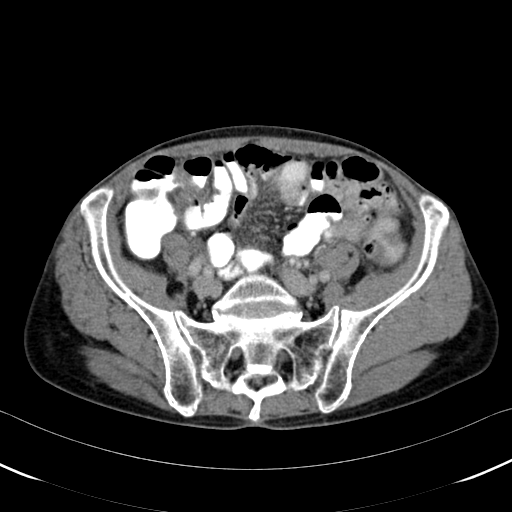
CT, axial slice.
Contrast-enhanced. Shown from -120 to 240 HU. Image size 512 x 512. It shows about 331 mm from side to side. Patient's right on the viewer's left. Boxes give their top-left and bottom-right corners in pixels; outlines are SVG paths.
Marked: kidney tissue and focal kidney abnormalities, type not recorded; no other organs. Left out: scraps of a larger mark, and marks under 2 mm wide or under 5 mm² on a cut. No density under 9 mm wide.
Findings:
No kidney is on this slice, which lies less than 3 cm below the level of the kidneys.